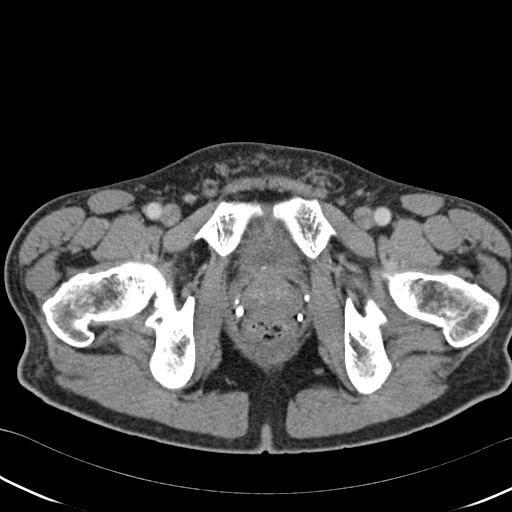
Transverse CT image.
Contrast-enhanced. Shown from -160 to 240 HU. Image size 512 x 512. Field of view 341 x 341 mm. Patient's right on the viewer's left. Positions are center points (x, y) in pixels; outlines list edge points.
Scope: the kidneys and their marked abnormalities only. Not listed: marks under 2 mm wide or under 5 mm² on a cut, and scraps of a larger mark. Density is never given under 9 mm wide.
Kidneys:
The slice lies below the level of the kidneys, by about 20 cm; no kidney tissue is cut.